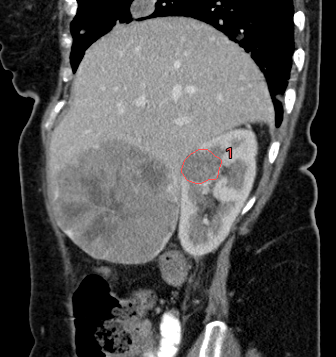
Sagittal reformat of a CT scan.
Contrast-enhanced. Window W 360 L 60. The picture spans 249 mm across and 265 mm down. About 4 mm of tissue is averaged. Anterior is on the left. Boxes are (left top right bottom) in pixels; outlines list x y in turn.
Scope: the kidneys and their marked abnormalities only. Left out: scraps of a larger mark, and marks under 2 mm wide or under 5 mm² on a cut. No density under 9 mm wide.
Right kidney tissue: outline (239 129 250 130 255 135 257 142 256 175 252 189 245 204 240 211 238 218 232 227 231 232 225 240 214 252 200 259 193 259 186 254 179 240 179 221 181 216 183 175 188 179 196 182 201 182 208 178 215 178 220 161 206 151 195 151 202 143 207 142 214 137).
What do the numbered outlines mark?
1. Focal lesion of the right kidney, anterior part, 28 by 23 mm, about 65 HU inside, lower than the kidney tissue beside it (about 95 HU).